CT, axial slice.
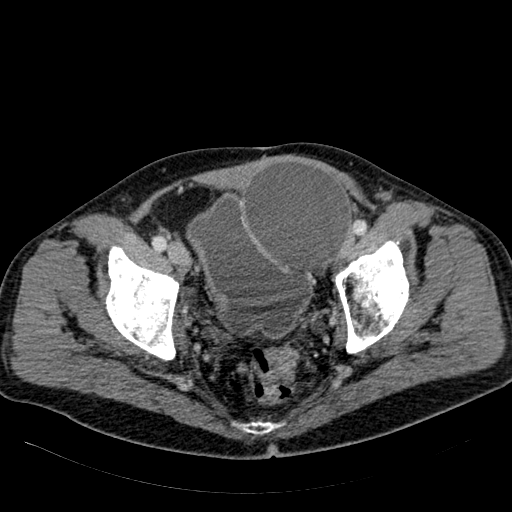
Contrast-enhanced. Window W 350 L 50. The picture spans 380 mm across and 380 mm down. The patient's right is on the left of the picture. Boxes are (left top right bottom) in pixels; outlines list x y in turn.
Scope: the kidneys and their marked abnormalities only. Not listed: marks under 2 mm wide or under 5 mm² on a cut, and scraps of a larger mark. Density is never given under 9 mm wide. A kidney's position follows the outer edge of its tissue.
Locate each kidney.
No kidney is on this slice, which lies about 14 cm below the level of the kidneys.
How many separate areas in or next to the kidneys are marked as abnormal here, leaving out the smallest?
None.